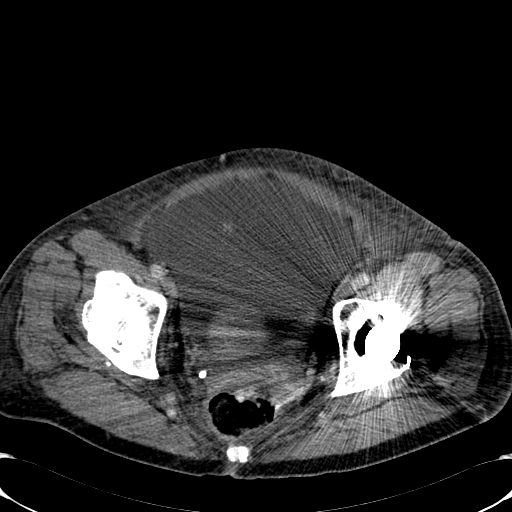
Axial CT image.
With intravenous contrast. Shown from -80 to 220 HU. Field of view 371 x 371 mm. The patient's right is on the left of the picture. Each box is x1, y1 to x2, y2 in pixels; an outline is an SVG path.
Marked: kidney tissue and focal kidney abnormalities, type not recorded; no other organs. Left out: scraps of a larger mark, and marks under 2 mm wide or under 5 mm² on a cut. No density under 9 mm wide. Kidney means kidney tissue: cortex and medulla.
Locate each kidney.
The slice lies below the level of the kidneys, by roughly 13 cm; no kidney tissue is cut.
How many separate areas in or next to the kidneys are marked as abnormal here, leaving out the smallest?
None.